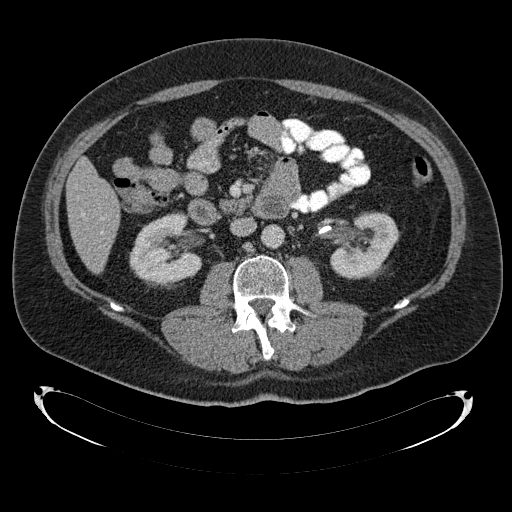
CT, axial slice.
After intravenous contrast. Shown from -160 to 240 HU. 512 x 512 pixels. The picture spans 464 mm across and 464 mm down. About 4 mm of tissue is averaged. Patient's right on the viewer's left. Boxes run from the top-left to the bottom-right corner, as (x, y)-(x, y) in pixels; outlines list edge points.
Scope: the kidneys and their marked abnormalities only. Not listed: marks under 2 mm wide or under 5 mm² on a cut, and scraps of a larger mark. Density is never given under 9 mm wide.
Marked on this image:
Right kidney tissue: outline (175, 213) (181, 213) (187, 217) (187, 221) (181, 234) (176, 238) (173, 238) (170, 235) (164, 238) (159, 244) (159, 245) (161, 247) (168, 249) (167, 259) (170, 263) (189, 253) (202, 258) (200, 269) (193, 277) (188, 277) (186, 279) (166, 285) (155, 284) (140, 278) (133, 271) (130, 261) (130, 257) (132, 256) (132, 249) (140, 232) (155, 220), at the level of its interpolar region. Left kidney tissue: outline (371, 212) (384, 213) (391, 218) (396, 225) (399, 234) (397, 242) (384, 262) (372, 274) (357, 279) (347, 279) (338, 275) (334, 272) (330, 265) (332, 254) (336, 250) (343, 248) (351, 253) (358, 249) (361, 252) (366, 250) (370, 243) (373, 233) (370, 229) (367, 228) (356, 228) (354, 226) (354, 220) (356, 217).
No focal lesion is recorded in either kidney on this cut.